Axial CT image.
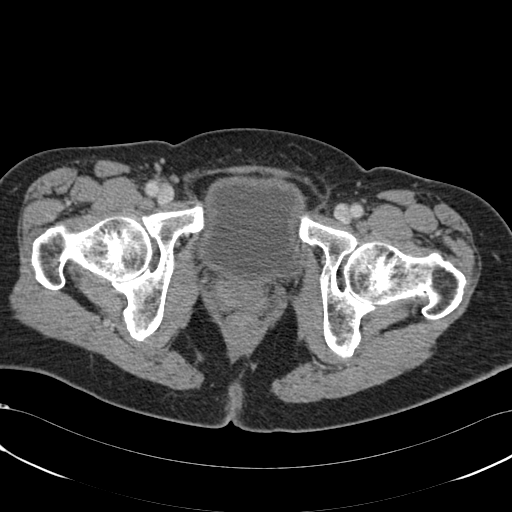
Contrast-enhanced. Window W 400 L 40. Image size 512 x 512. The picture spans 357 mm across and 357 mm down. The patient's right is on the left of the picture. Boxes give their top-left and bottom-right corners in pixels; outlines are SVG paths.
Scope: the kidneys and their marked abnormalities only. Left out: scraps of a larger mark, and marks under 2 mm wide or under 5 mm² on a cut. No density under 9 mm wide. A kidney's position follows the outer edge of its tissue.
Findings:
This slice is roughly 14 cm below the level of the kidneys and shows no kidney.